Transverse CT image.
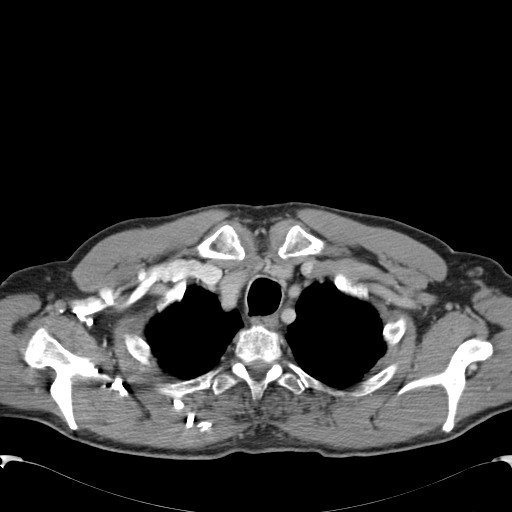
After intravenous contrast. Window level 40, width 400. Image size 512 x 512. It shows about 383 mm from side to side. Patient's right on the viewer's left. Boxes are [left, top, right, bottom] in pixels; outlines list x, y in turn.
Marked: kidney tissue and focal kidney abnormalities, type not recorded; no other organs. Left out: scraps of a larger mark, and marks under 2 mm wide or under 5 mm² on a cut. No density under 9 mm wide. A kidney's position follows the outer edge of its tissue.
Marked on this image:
The slice lies above the level of the kidneys, by about 23 cm; no kidney tissue is cut.